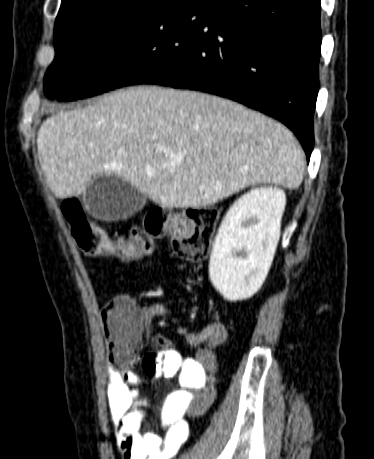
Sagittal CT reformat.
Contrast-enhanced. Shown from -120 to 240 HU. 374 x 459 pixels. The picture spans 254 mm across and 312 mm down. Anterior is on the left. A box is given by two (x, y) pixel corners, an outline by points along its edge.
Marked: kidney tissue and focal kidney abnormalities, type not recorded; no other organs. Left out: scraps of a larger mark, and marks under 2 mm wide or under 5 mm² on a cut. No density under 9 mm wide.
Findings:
The right renal parenchyma is at (207, 186)-(288, 302).
No focal abnormality is marked in the right kidney on this image.